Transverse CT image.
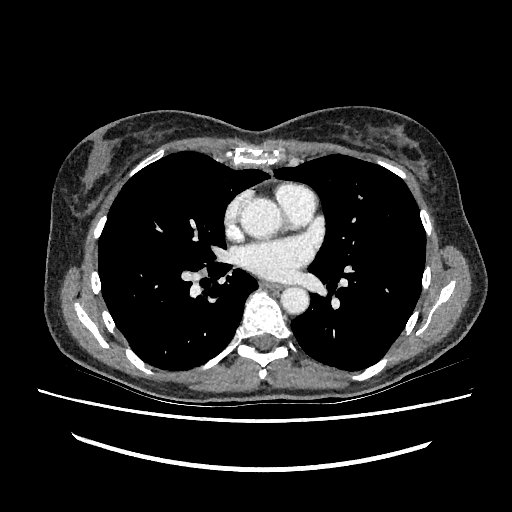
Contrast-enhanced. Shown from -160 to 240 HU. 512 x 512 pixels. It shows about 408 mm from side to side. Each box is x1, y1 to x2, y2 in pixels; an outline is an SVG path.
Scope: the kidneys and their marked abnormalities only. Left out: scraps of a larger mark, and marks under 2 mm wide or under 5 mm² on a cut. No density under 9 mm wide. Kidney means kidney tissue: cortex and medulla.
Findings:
The slice lies above the level of the kidneys, by roughly 12 cm; no kidney tissue is cut.